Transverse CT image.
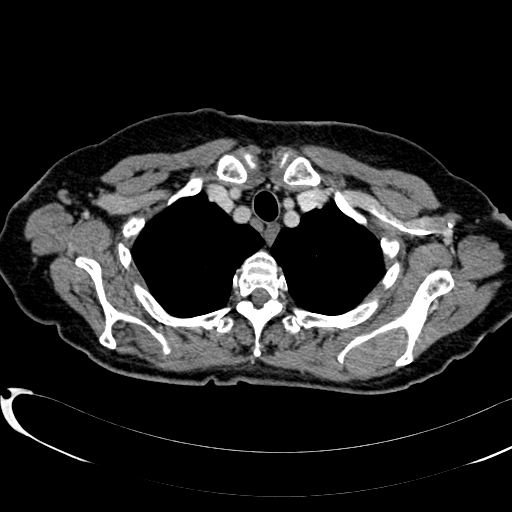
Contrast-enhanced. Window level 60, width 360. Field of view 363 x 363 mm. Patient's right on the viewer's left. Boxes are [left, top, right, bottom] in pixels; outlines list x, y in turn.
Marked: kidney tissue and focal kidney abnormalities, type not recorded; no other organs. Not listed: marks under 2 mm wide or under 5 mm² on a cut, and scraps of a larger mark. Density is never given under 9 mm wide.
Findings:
No kidney is on this slice, which lies roughly 23 cm above the level of the kidneys.